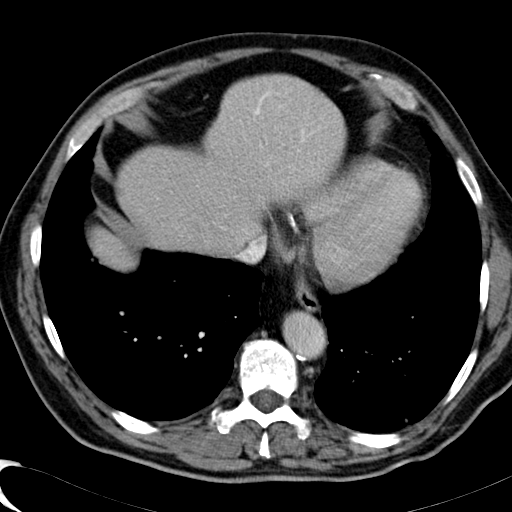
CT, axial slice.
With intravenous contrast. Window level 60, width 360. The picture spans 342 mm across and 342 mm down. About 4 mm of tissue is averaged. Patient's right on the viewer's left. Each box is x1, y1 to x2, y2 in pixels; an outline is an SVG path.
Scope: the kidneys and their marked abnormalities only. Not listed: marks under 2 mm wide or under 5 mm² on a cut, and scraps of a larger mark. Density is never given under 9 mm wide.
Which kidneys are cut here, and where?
This slice is about 7 cm above the level of the kidneys and shows no kidney.
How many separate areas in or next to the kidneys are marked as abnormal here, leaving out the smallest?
None.